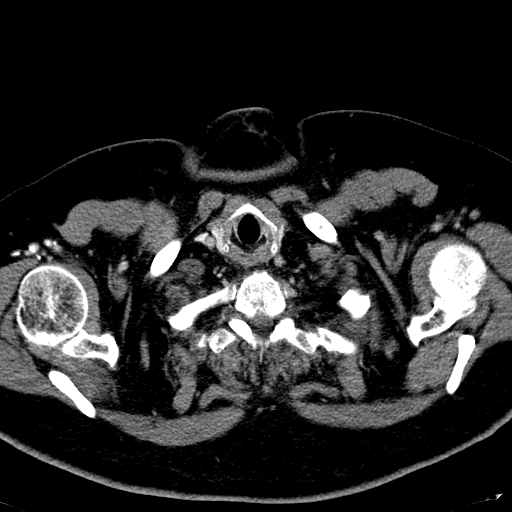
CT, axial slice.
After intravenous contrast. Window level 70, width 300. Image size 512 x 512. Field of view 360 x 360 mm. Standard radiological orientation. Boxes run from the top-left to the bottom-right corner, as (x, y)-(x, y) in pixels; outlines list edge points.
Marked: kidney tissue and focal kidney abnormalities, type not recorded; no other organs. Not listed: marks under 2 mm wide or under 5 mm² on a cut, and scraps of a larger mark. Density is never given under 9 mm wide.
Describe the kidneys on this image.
This slice is about 27 cm above the level of the kidneys and shows no kidney.